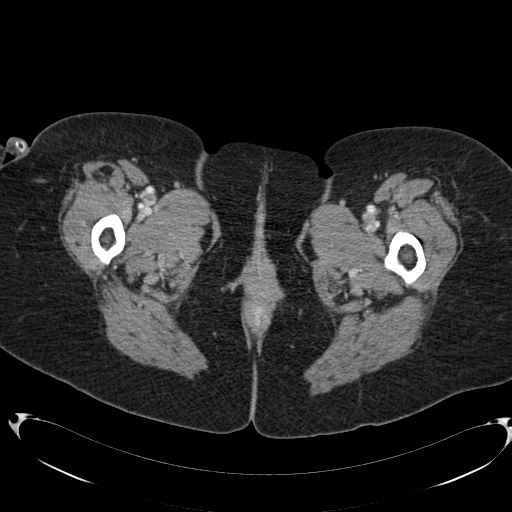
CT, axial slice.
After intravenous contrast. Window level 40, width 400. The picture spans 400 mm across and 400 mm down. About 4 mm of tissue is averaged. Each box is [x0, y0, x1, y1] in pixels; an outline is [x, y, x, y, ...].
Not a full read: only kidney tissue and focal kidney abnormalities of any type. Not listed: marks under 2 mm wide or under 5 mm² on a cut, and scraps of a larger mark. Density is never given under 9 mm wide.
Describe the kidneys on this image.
This slice is roughly 21 cm below the level of the kidneys and shows no kidney.